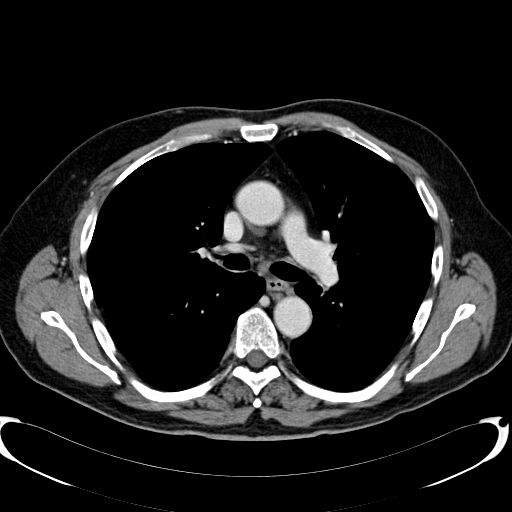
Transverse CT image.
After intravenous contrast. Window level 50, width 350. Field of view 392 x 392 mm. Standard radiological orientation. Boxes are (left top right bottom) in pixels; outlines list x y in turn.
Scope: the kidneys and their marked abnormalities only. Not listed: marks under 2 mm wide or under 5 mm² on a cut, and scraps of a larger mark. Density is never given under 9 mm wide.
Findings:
The slice lies above the level of the kidneys, by about 16 cm; no kidney tissue is cut.